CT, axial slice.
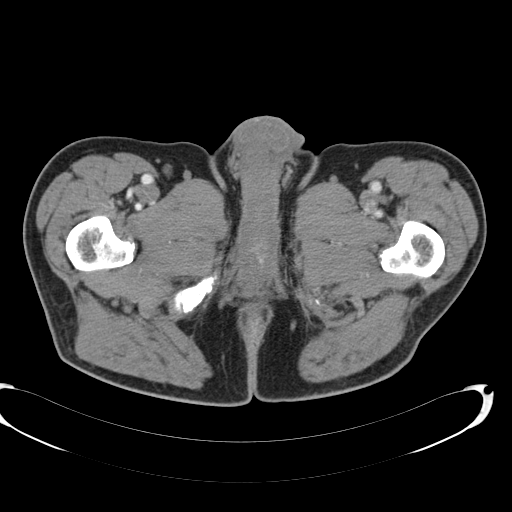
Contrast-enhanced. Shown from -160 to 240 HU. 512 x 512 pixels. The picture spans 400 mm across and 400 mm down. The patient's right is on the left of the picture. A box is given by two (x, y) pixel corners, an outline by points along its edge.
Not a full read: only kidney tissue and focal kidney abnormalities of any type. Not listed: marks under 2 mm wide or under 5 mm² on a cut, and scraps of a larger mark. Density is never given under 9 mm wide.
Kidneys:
This slice is about 24 cm below the level of the kidney and shows no kidney.